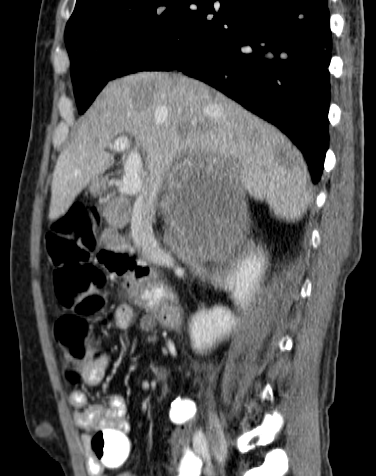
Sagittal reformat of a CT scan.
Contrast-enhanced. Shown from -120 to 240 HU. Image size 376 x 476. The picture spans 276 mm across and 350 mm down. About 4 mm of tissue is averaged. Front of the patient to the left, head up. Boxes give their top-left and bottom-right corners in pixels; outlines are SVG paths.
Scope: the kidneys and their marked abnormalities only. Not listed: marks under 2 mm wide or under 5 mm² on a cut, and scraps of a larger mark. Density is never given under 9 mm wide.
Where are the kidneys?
Right kidney tissue: in two parts, outline M219 307H225L227 310L232 312L238 324L220 339V343L211 346L206 353H199L194 349L191 342L190 327L192 320L196 317L195 315L200 312Z and outline M253 252L265 254V268L261 276L262 281L253 292V296L250 302L247 304V306H237L233 293L227 288H225L221 280L227 277L230 271L239 262L243 261Z.
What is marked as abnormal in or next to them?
No focal abnormality is recorded in the right kidney on this cut.